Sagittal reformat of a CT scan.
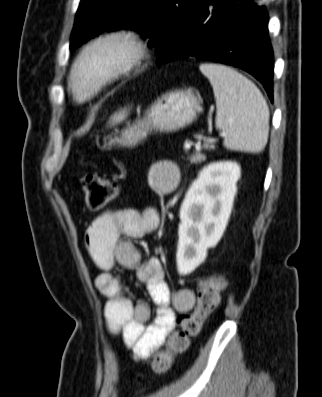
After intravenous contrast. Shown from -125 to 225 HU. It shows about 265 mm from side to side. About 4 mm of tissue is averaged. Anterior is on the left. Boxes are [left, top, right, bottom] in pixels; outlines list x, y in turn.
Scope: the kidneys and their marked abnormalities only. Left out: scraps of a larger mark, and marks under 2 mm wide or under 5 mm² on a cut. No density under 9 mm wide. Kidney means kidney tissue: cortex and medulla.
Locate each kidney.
The left renal parenchyma is at [174, 159, 242, 277].
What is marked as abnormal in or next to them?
No focal abnormality is marked in the left kidney on this image.